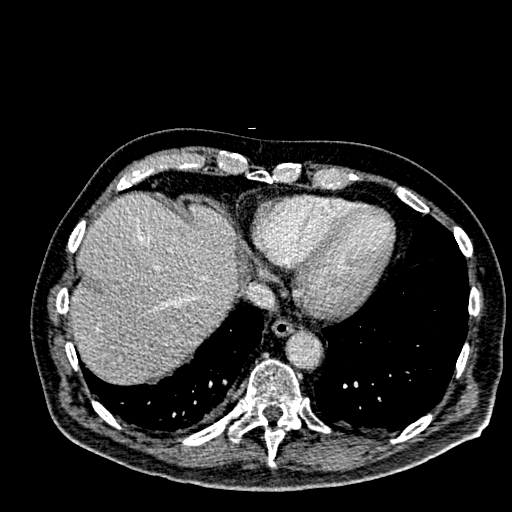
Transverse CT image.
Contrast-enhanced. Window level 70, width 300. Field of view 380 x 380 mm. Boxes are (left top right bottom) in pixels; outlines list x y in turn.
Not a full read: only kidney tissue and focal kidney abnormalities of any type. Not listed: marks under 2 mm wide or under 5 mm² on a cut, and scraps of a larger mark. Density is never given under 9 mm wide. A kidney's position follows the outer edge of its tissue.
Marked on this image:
This slice is roughly 7 cm above the level of the kidney and shows no kidney.